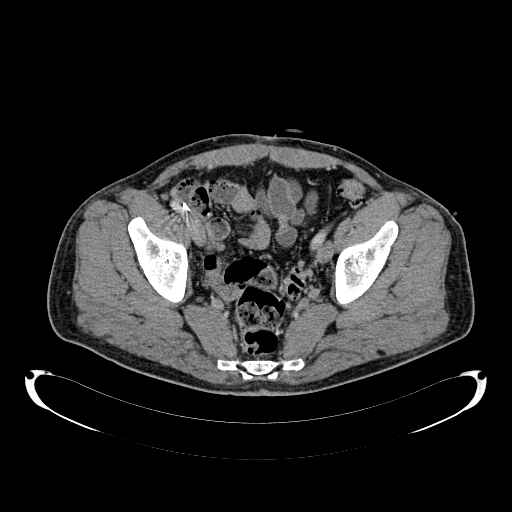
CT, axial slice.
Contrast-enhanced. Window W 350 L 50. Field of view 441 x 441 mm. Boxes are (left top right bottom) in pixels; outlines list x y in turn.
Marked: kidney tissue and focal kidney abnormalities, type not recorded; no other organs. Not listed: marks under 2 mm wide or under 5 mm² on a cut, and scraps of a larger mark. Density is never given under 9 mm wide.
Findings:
The slice lies below the level of the kidneys, by about 11 cm; no kidney tissue is cut.